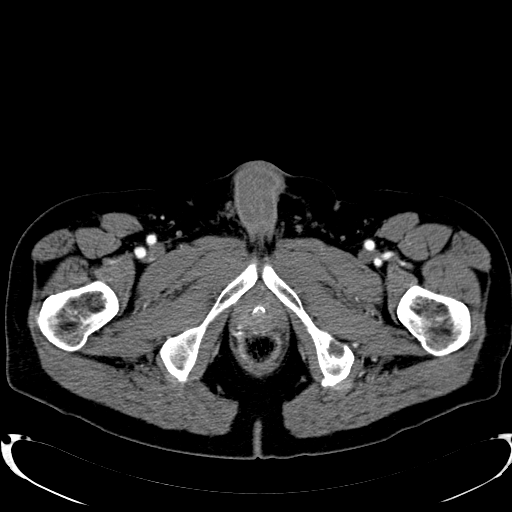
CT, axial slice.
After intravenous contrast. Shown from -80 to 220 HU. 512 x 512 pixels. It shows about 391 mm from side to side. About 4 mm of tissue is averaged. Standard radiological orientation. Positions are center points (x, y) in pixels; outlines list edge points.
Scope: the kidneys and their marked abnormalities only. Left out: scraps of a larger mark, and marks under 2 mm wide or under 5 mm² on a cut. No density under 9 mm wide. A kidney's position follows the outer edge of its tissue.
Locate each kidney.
No kidney is on this slice, which lies about 21 cm below the level of the kidney.
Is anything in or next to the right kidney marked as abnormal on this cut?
No.
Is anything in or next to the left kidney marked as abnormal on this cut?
No.